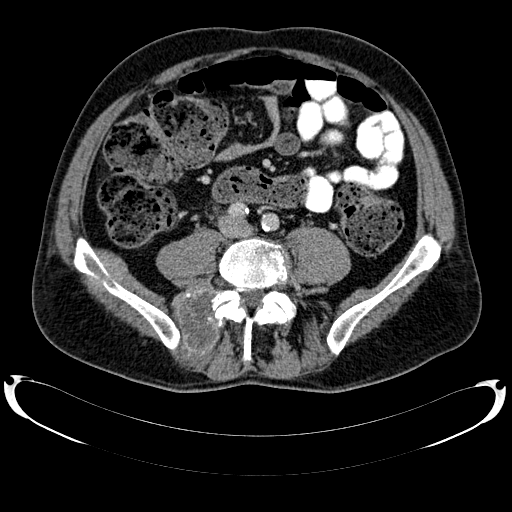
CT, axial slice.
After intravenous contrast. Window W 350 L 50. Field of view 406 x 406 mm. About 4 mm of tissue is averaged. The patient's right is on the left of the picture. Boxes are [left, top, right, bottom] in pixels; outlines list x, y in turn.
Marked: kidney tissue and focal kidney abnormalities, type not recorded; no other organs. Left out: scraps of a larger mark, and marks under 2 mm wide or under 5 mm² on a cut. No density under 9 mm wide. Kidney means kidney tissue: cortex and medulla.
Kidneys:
This slice is roughly 3 cm below the level of the kidneys and shows no kidney.